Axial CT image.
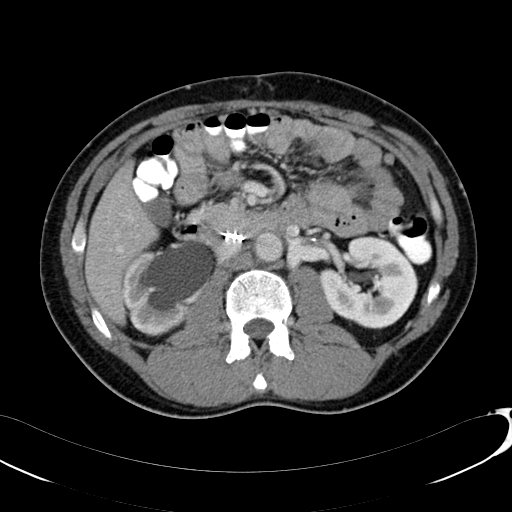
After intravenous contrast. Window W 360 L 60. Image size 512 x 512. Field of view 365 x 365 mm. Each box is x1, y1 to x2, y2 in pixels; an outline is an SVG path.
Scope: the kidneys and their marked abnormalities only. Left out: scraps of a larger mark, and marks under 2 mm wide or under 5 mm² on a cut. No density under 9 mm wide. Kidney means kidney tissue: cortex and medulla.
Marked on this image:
Right kidney x1=122 y1=252 x2=192 y2=338; the slice crosses its interpolar region. The left renal parenchyma is at x1=319 y1=235 x2=420 y2=330, cut through its interpolar region.
No focal abnormality is marked in either kidney on this image.